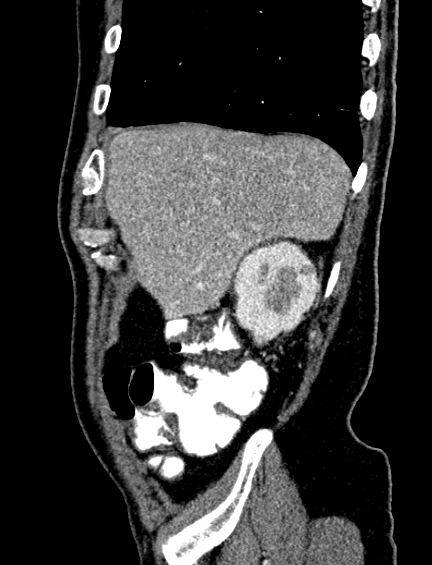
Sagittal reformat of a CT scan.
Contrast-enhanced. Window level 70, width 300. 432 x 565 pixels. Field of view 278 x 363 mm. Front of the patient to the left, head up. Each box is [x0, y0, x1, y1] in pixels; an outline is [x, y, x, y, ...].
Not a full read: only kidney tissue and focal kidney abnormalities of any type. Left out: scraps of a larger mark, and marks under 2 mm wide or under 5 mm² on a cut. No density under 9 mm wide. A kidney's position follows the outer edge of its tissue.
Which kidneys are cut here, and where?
Right kidney tissue: outline [274, 244, 292, 244, 305, 254, 311, 262, 312, 267, 307, 268, 305, 266, 303, 272, 306, 274, 316, 275, 317, 289, 313, 302, 305, 311, 302, 318, 295, 326, 288, 330, 283, 330, 270, 341, 260, 341, 258, 338, 254, 337, 252, 333, 241, 323, 237, 316, 238, 284, 236, 275, 240, 264, 250, 252, 260, 248, 269, 247].
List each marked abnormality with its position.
Right renal focal lesion, at [255, 338, 268, 346]; only its edge is cut here.
Focal lesion of the right kidney, posterior part, 7 x 6 mm, at [302, 265, 315, 276].